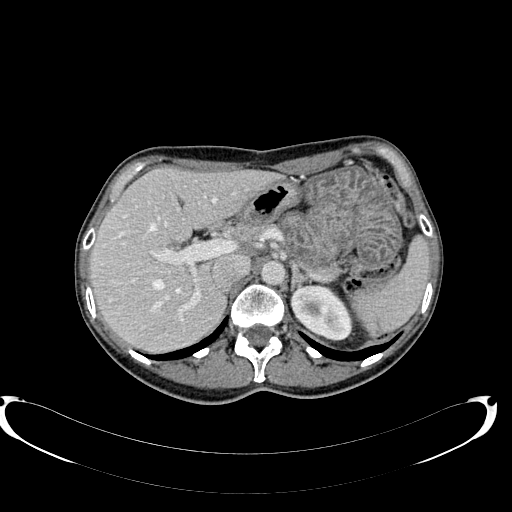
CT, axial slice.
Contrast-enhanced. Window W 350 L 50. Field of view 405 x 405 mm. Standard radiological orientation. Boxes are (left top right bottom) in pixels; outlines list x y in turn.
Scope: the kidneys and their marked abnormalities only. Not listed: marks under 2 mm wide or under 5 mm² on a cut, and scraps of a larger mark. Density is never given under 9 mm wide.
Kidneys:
No right kidney on this image. Left kidney tissue: outline (307 287 323 287 328 289 345 306 349 315 350 330 347 335 341 339 342 340 332 340 334 339 328 338 309 329 299 320 295 314 291 304 291 298 298 291), cut through its upper pole.
The left kidney shows no marked abnormality here.